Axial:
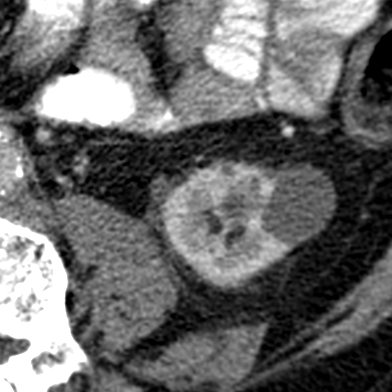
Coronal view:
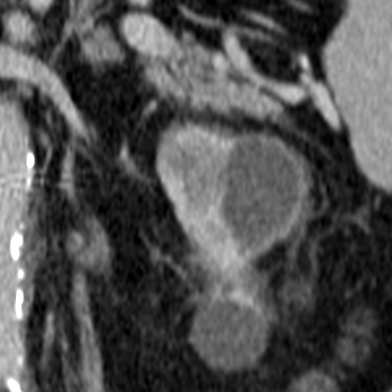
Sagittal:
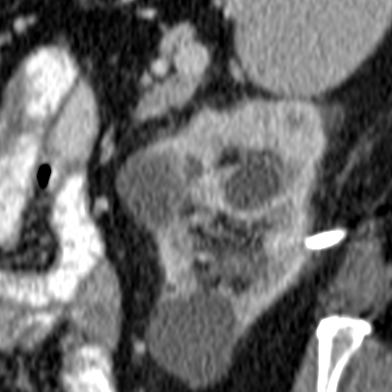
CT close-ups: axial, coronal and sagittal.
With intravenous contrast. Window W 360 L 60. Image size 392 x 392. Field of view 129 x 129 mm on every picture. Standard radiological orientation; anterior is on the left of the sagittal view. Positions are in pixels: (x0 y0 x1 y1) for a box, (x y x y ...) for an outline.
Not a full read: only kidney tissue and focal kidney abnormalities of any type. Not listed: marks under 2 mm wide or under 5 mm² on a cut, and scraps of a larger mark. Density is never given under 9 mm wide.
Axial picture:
Left kidney tissue: outline (214 160 221 161 219 165 219 171 224 176 229 176 231 178 234 178 237 175 235 166 238 160 252 163 260 168 271 171 269 175 269 182 272 190 269 194 266 210 261 218 261 224 269 234 279 239 295 243 290 254 286 255 273 268 265 271 252 281 247 281 237 286 212 286 204 283 192 271 188 270 180 262 167 236 167 223 164 219 164 203 167 198 172 195 182 177 188 171 199 168); the slice crosses its lower pole.
- 19 mm focal lesion of the left kidney, medial part, at (144 172 177 235); average density 5 HU, near water density, darker than the nearby kidney tissue (about 110 HU).
- The left kidney has a focal lesion of 7 mm, anterior part, at (217 158 239 180).
- Focal lesion of the left kidney, lateral part, 27 mm, at (259 162 339 244); attenuation near 10 HU, near water density.
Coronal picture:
Left kidney tissue: outline (189 125 205 125 240 139 238 145 231 152 229 158 225 187 222 195 222 212 239 249 242 251 256 251 261 253 261 259 254 271 253 276 258 289 267 298 267 303 263 309 265 312 263 314 252 310 240 301 213 301 205 305 199 304 201 291 196 282 195 268 188 258 187 236 180 229 175 219 175 213 169 194 161 181 160 172 157 167 156 153 158 145 157 138 163 136 170 130).
- Focal lesion of the left kidney, at (166 150 192 166); only its edge is cut here.
- Focal lesion of the left kidney, lower pole, 30 mm, at (189 298 281 374).
- Focal lesion of the left kidney, at (218 282 239 295).
- 40 mm focal lesion of the left kidney, lateral part, at (220 131 312 254).
- The left kidney has a focal lesion of 9 mm, at (288 280 317 304).
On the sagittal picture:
Left kidney tissue: outline (262 100 311 101 318 102 323 107 323 124 321 130 325 141 325 155 313 191 312 204 312 235 315 254 305 272 263 313 253 331 242 341 236 357 232 357 231 349 238 337 239 323 233 309 214 293 214 289 226 288 232 292 239 293 267 272 268 246 265 236 260 232 261 227 259 225 238 223 229 219 224 213 218 219 206 223 191 224 187 230 196 236 198 244 205 249 205 255 198 272 208 286 212 288 212 292 196 293 190 297 174 297 173 292 176 290 175 287 172 284 163 282 163 268 160 258 146 231 151 229 157 233 161 233 175 221 173 204 178 194 179 177 172 171 163 157 155 153 145 153 142 151 142 147 150 138 162 137 168 133 184 132 190 127 203 107 218 106 225 109 235 109 245 104).
- 29 mm focal lesion of the left kidney, anterior part, outline (137 152 155 152 165 156 177 173 179 173 186 164 187 153 197 157 200 162 201 177 180 180 179 194 174 204 176 222 170 229 162 234 153 233 135 220 129 214 126 204 118 195 118 185 116 181 118 175 126 162).
- Focal lesion of the left kidney, at (146 291 241 391); cut off by the picture's edge.
- Left renal focal lesion, anterior part, at (159 282 178 295).
- The left kidney has a focal lesion of 20 mm, at (221 158 282 213).
The focal lesion at (217 158 239 180) (axial), (218 282 239 295) (coronal) and (159 282 178 295) (sagittal) is one and the same: left kidney, anterior lower pole, 7 mm on the axial cut.